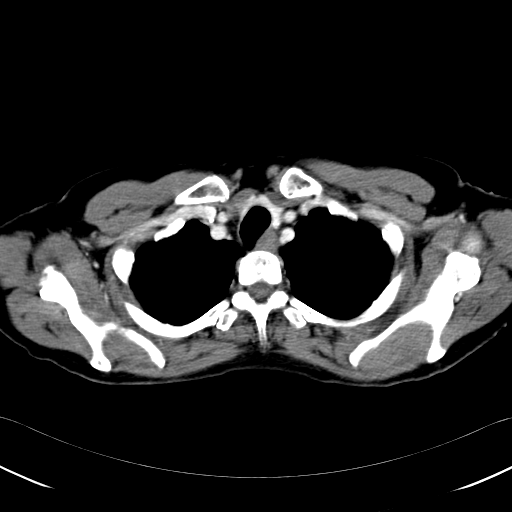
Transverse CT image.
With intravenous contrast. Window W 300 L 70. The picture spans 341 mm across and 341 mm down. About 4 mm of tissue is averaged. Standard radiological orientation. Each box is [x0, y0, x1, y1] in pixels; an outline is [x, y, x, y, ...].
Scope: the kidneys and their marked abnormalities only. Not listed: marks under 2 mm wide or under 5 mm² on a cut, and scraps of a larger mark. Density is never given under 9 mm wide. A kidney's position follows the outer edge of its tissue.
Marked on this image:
The slice lies above the level of the kidneys, by about 21 cm; no kidney tissue is cut.